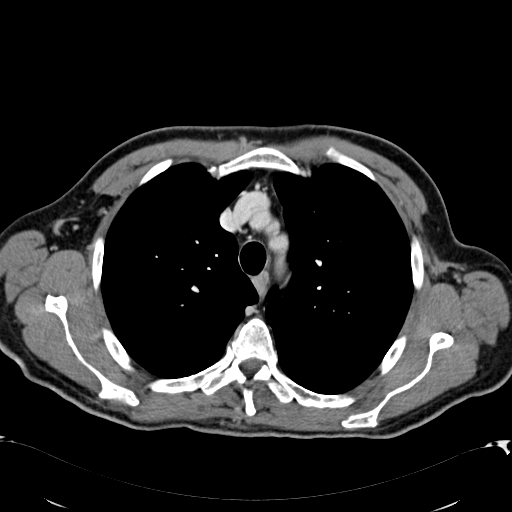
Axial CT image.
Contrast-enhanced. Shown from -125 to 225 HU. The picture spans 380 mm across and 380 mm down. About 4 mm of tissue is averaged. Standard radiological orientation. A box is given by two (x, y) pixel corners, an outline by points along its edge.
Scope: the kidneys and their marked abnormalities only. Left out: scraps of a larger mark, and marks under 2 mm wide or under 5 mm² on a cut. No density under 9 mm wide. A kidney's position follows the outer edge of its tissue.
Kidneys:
The slice lies above the level of the kidneys, by about 19 cm; no kidney tissue is cut.